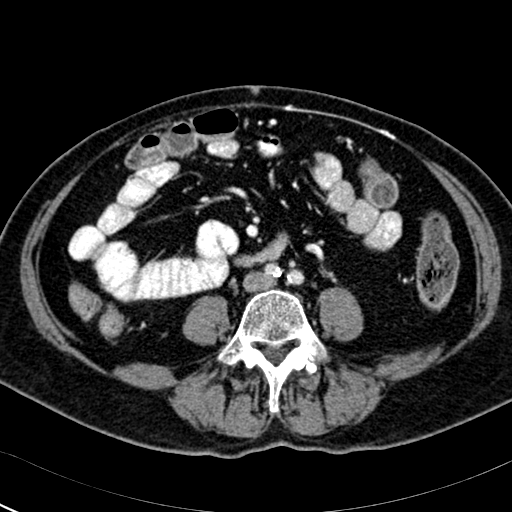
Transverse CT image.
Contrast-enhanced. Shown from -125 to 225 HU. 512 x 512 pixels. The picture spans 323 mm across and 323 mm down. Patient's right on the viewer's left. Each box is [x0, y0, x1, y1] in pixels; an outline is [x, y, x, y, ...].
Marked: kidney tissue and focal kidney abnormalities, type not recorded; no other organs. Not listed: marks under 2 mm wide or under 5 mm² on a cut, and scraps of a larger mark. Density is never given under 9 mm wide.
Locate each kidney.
No kidney is on this slice, which lies less than 3 cm below the level of the kidneys.
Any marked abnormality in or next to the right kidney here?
No.
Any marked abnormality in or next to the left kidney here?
No.